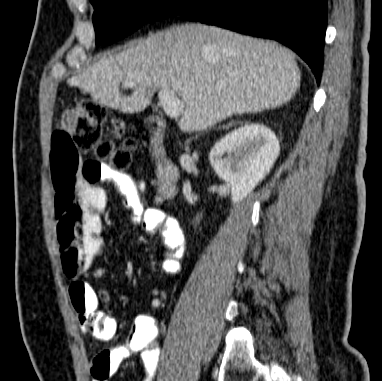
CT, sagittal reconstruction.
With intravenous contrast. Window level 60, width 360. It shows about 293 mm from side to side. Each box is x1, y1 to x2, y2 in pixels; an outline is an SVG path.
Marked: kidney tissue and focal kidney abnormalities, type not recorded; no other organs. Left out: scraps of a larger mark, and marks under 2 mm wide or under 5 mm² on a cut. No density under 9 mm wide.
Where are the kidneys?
The right renal parenchyma is at x1=208 y1=119 x2=281 y2=203.
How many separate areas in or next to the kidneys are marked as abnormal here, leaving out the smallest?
None.
No focal abnormality is marked in the right kidney on this image.